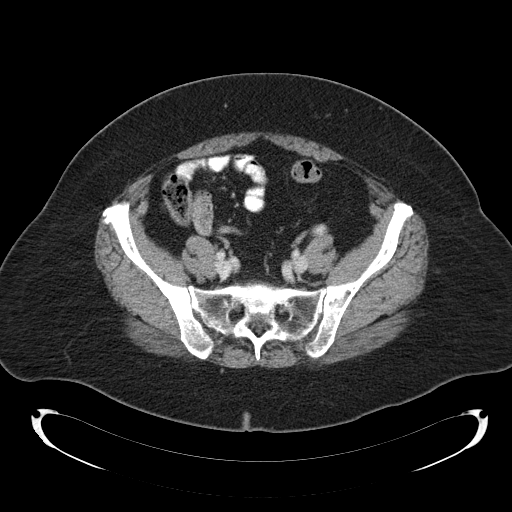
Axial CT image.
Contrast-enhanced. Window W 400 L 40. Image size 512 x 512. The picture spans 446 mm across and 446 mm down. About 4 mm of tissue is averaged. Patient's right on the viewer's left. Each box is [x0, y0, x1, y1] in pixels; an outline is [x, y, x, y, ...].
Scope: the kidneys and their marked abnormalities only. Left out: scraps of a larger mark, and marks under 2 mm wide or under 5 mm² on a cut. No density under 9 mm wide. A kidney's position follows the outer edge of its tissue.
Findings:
This slice is about 7 cm below the level of the kidneys and shows no kidney.